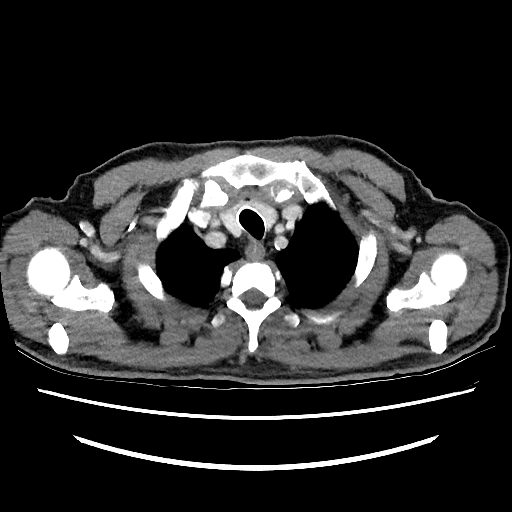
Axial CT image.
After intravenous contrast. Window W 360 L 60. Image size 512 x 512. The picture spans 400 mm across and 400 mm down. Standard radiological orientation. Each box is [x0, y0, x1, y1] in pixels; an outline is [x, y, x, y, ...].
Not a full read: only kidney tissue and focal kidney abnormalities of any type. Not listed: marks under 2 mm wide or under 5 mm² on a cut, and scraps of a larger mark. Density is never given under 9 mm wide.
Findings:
This slice is about 22 cm above the level of the kidneys and shows no kidney.